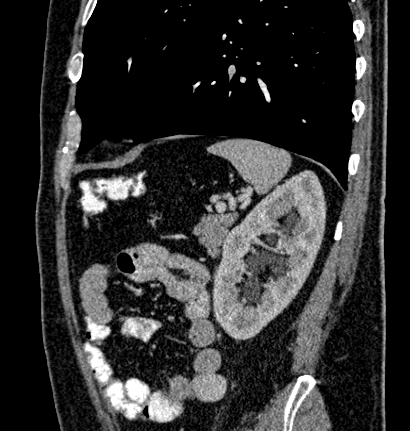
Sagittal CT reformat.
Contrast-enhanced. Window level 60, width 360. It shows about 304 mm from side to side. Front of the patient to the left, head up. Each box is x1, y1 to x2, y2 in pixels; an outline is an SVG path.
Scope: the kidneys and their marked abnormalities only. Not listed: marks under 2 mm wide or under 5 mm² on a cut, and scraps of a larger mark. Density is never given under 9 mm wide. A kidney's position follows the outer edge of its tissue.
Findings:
Left kidney tissue: outline M303 171H312L316 175L317 179L322 186L324 198L326 201V226L324 230L323 240L317 251V255L313 263L312 269L305 280L303 286L286 309L263 328L255 337L249 340L237 341L232 338L216 321L214 312L215 274L222 260L223 246L225 244L226 237L234 227L242 222L243 219L249 214V212L252 211L261 200H263L286 181Z.
No focal abnormality is marked in the left kidney on this image.